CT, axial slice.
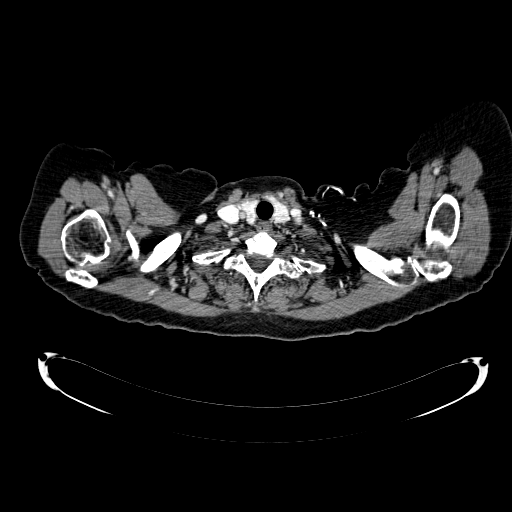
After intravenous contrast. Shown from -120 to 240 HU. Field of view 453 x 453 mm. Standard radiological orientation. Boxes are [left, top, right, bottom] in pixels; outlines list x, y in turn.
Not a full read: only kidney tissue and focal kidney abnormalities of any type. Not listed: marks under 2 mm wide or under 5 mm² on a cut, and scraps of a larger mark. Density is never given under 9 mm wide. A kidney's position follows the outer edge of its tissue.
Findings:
The slice lies above the level of the kidneys, by roughly 27 cm; no kidney tissue is cut.